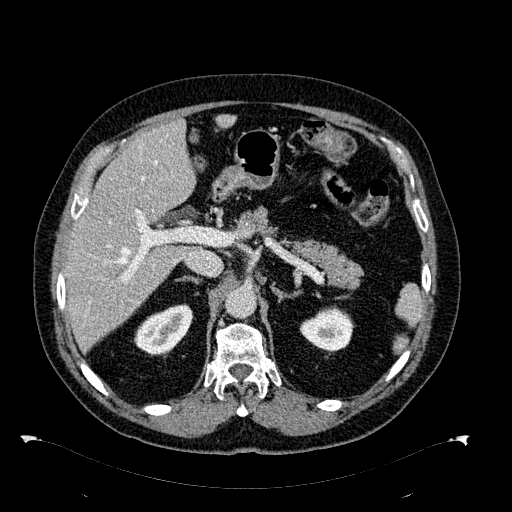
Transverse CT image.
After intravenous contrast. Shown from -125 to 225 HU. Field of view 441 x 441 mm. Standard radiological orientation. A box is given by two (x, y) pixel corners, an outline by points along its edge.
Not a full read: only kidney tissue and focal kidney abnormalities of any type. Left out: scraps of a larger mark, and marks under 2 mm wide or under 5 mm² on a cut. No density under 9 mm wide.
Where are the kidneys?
Right kidney tissue: outline (176, 305) (187, 305) (192, 310) (193, 313) (192, 324) (190, 325) (185, 336) (170, 351) (163, 354) (150, 354) (144, 351) (143, 349) (140, 349) (136, 345) (135, 341) (136, 333) (140, 325) (152, 315) (175, 307), cut through its upper pole. Left kidney tissue: outline (331, 307) (337, 307) (345, 311) (351, 317) (353, 322) (351, 339) (349, 340) (347, 346) (339, 349) (338, 351) (327, 351) (326, 349) (320, 348) (312, 344) (308, 339) (304, 337) (304, 335) (301, 332) (301, 324) (304, 320) (314, 317) (320, 310), at the level of its upper pole.
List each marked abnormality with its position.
No focal abnormality is marked in either kidney on this image.